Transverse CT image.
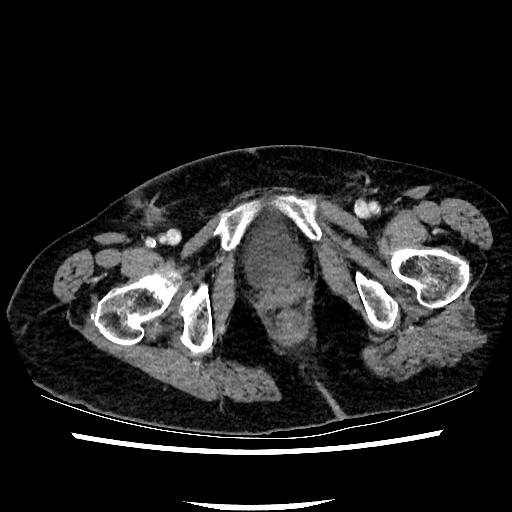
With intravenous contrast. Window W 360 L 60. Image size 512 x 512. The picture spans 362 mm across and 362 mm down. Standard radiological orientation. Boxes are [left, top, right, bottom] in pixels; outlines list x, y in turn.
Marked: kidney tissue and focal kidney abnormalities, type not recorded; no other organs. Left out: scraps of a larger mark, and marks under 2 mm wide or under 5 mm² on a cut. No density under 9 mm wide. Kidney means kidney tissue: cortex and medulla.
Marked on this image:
This slice is roughly 18 cm below the level of the kidneys and shows no kidney.